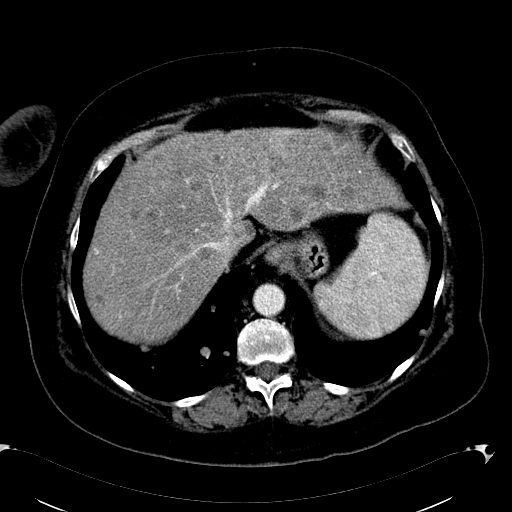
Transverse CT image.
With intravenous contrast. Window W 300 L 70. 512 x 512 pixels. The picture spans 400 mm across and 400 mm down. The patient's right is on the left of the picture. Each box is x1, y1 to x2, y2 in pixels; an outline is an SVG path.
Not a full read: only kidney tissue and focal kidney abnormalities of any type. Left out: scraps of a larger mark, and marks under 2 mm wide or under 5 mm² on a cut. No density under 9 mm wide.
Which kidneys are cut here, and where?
The slice lies above the level of the kidneys, by less than 3 cm; no kidney tissue is cut.
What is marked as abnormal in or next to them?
None.